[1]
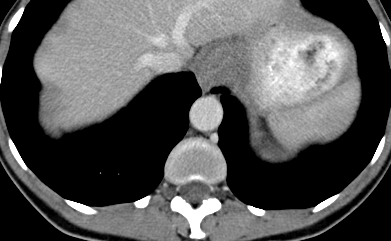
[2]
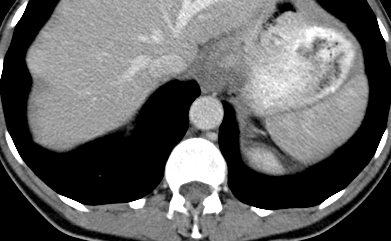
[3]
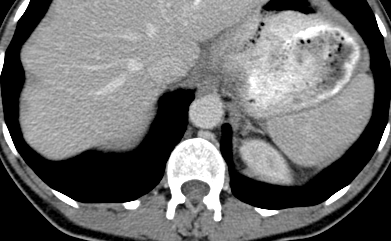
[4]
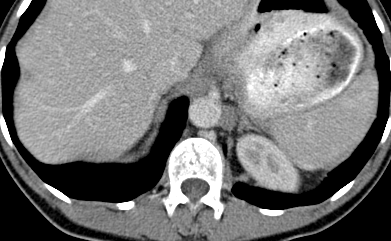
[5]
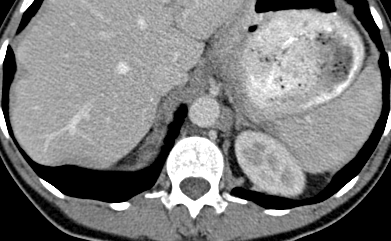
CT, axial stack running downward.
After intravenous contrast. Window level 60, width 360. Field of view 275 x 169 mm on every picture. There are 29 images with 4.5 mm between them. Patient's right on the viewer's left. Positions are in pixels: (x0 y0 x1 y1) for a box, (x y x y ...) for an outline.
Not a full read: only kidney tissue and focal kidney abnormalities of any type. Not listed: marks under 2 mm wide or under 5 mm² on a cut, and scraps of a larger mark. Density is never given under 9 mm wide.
The left kidney comes into view on image 2. Images 1 to 5: no focal abnormality recorded.
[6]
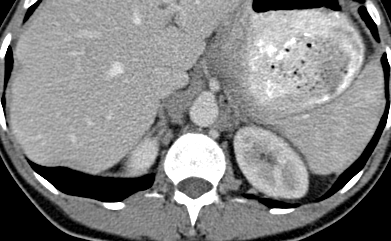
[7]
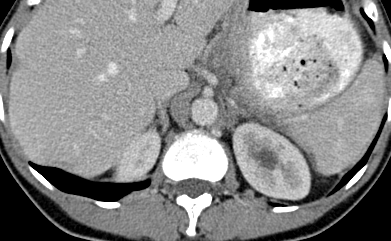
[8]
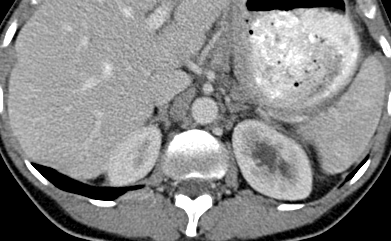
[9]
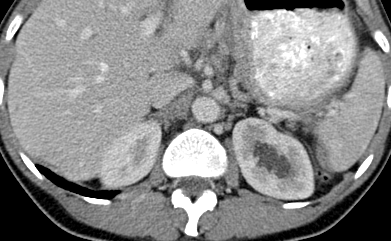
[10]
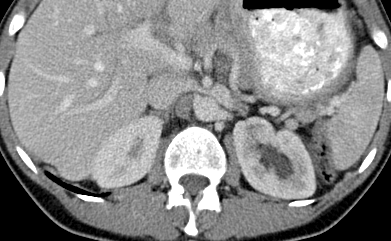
The right kidney comes into view on image 6. On image 6, right kidney (124 137 159 178) and left kidney (232 125 310 200). Images 6 to 10: no focal abnormality recorded.
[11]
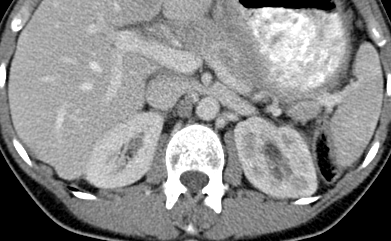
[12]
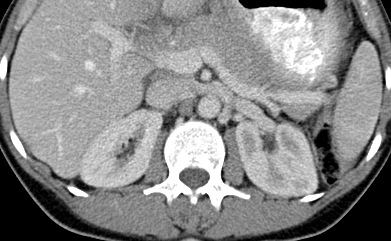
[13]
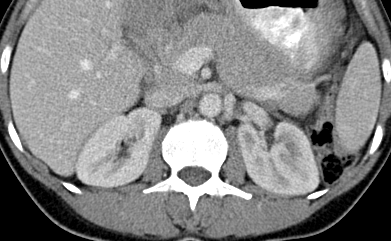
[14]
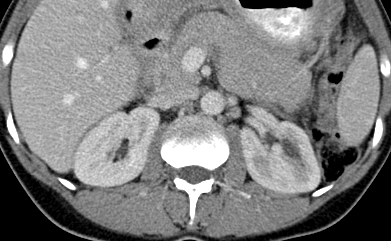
Image 14: right kidney (71 105 161 189) and left kidney (238 120 323 196). Images 11 to 14: no focal abnormality recorded.
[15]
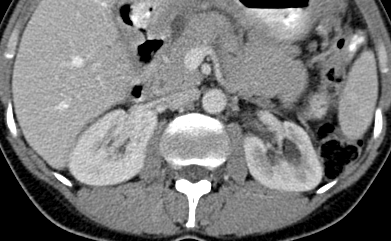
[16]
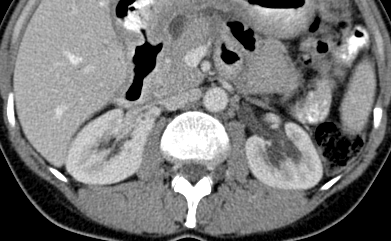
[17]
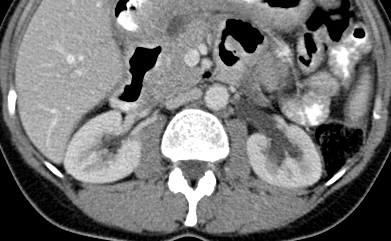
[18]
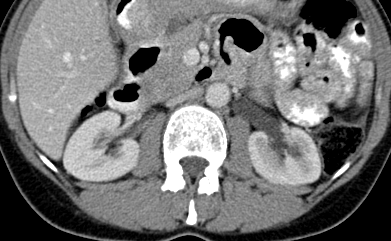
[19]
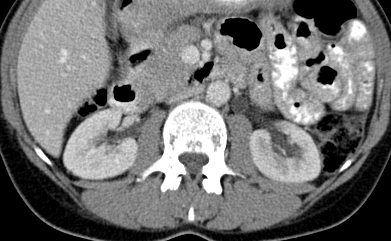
Image 16: right kidney (63 107 154 186) and left kidney (244 120 325 193).
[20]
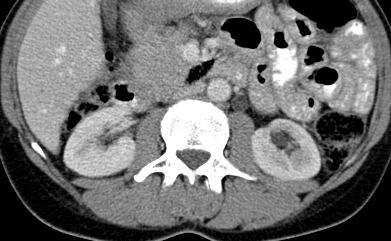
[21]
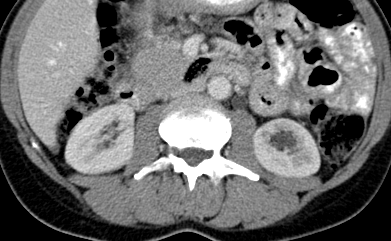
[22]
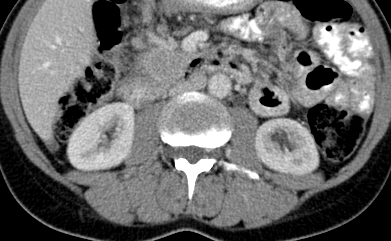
On image 22, right kidney (65 101 136 172) and left kidney (255 117 321 176).
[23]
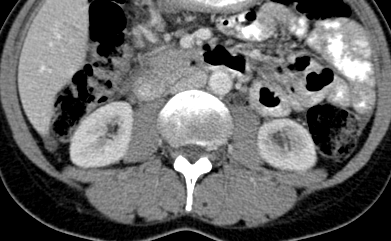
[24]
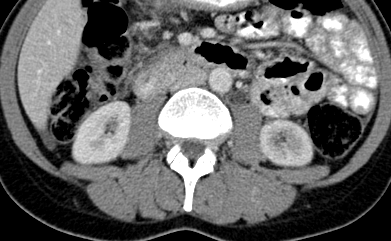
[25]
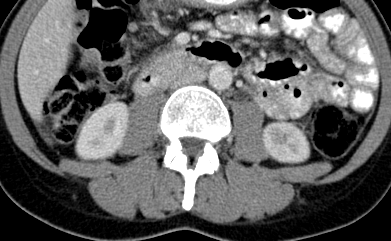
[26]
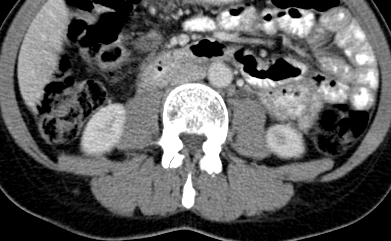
Image 23: right kidney (68 100 135 169) and left kidney (256 117 318 173). Focal abnormality of the left kidney, anteromedial lower pole, 0.8 x 0.4 cm, seen from image 23 to 24; on image 23 it is at (262 117 275 124).
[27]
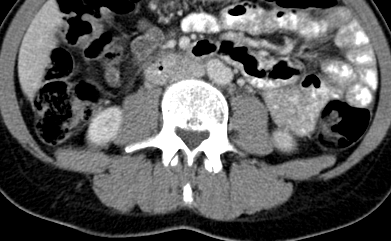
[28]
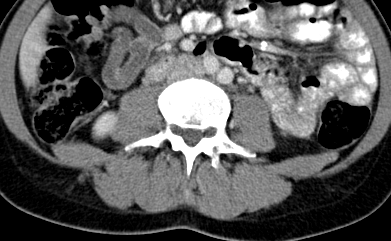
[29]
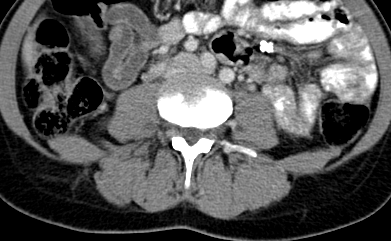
On image 27, right kidney (86 105 124 148) and left kidney (270 127 297 153). No focal abnormality is marked on images 27 to 29. The left kidney ends on image 27. Right kidney: last seen on image 28.
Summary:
Right kidney: about 11.5 cm long, about 150 mL of kidney tissue.
The left kidney measures about 12 cm from pole to pole (tissue volume about 170 mL), with one marked focal abnormality.